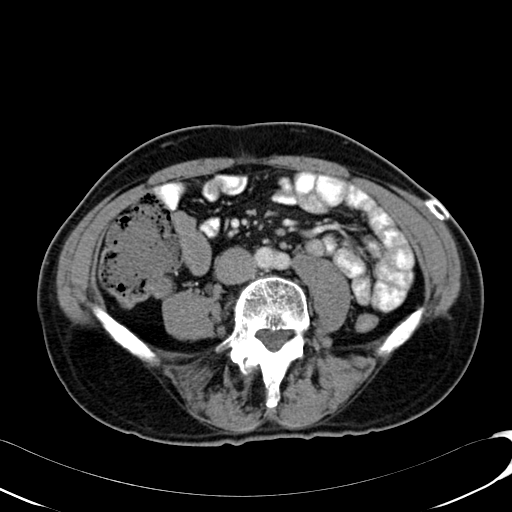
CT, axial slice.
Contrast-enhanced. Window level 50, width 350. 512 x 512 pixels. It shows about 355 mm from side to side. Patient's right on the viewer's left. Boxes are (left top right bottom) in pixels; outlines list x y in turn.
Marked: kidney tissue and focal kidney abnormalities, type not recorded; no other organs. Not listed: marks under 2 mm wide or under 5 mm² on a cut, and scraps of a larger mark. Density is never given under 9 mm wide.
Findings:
No kidney is on this slice, which lies less than 3 cm below the level of the kidneys.